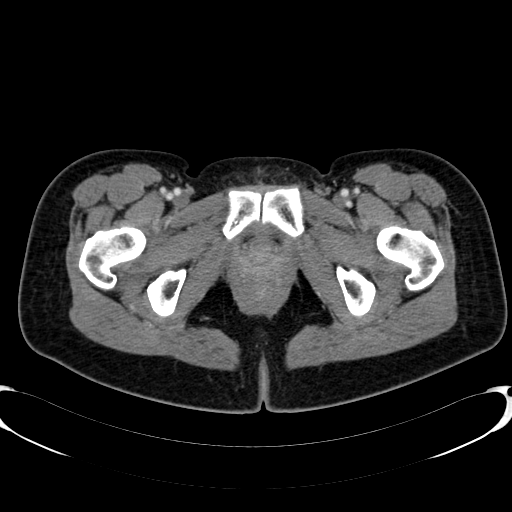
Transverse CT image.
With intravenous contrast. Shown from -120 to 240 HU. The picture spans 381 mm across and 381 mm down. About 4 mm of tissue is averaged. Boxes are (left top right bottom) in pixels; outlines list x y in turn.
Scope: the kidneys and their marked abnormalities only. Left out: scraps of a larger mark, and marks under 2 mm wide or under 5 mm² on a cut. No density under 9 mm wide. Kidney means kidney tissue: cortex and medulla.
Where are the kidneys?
No kidney is on this slice, which lies roughly 18 cm below the level of the kidneys.
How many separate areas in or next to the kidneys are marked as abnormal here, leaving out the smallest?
None.